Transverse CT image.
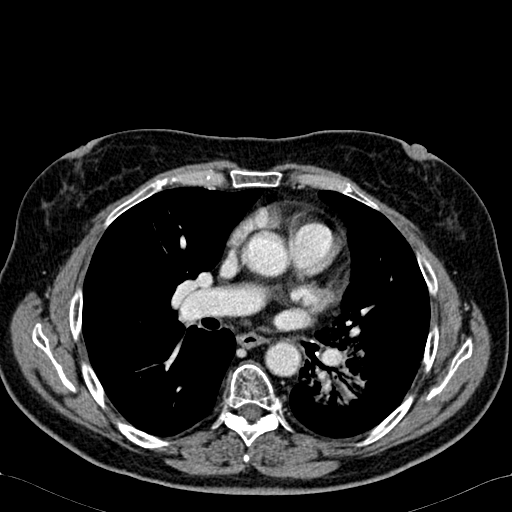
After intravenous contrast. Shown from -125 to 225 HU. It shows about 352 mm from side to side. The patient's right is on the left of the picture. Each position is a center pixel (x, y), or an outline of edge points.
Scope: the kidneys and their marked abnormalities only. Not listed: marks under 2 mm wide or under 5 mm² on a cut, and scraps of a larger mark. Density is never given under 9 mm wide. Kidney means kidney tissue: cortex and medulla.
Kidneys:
The slice lies above the level of the kidney, by roughly 14 cm; no kidney tissue is cut.